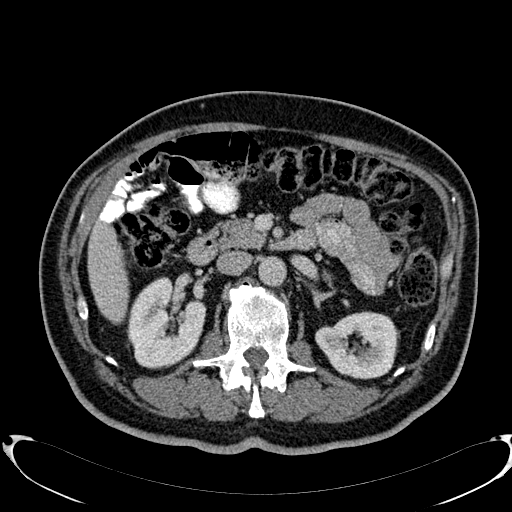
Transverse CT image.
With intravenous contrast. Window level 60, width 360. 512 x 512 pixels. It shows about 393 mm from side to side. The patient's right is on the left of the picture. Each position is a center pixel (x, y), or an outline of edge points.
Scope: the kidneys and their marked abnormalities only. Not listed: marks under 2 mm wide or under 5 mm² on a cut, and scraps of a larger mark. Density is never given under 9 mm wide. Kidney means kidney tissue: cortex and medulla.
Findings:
Right kidney tissue: outline (159, 279) (168, 279) (171, 281) (172, 284) (171, 300) (164, 307) (165, 312) (168, 315) (168, 322) (167, 326) (164, 329) (163, 336) (165, 339) (166, 339) (167, 337) (175, 336) (178, 333) (181, 323) (184, 320) (184, 311) (186, 307) (192, 302) (201, 302) (205, 305) (205, 322) (203, 323) (202, 331) (198, 337) (197, 344) (188, 356) (183, 358) (181, 361) (174, 363) (171, 366) (143, 366) (135, 358) (134, 348) (132, 342) (129, 339) (128, 331) (130, 314) (132, 313) (134, 302) (137, 299) (139, 293) (147, 285). Left kidney tissue: outline (363, 311) (386, 315) (395, 324) (397, 332) (396, 354) (392, 369) (387, 374) (378, 378) (354, 378) (350, 377) (349, 375) (339, 373) (332, 366) (326, 354) (320, 349) (317, 343) (317, 332) (320, 328) (333, 327) (341, 319) (346, 318) (349, 315) (362, 313).
No focal abnormality is recorded in either kidney on this cut.